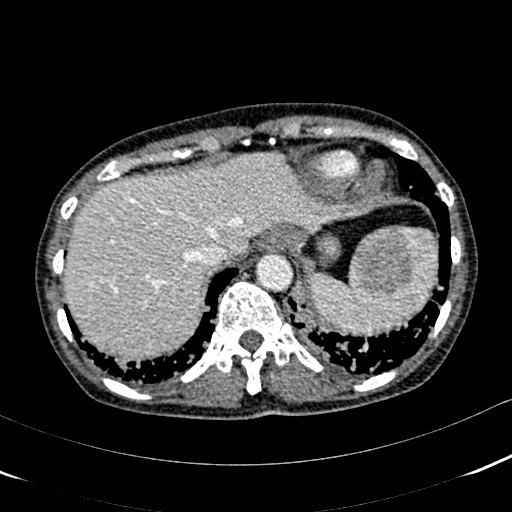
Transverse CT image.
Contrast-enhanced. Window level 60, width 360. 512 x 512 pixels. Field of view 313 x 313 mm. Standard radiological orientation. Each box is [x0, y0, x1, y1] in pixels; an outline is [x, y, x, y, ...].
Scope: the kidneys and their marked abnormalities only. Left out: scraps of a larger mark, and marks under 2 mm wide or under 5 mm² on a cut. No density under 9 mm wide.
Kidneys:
The slice lies above the level of the kidneys, by less than 3 cm; no kidney tissue is cut.